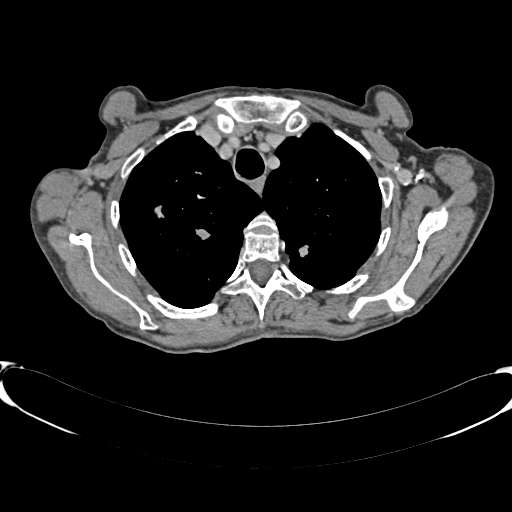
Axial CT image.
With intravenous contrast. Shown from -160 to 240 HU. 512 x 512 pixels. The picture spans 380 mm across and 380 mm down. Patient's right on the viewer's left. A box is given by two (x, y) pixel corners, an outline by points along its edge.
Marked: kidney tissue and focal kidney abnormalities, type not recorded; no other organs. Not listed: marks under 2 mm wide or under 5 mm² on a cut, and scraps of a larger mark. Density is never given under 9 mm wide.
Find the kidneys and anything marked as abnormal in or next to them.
No kidney is on this slice, which lies about 19 cm above the level of the kidneys.